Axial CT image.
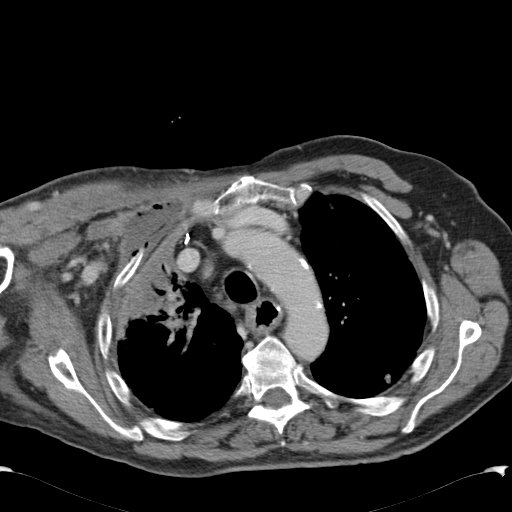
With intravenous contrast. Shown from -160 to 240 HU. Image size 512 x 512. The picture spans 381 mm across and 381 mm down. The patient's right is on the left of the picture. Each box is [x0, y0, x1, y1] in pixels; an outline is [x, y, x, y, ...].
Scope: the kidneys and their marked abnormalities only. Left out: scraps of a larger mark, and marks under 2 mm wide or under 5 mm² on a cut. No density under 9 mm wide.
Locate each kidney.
No kidney is on this slice, which lies about 19 cm above the level of the kidneys.
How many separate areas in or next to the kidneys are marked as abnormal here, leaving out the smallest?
None.